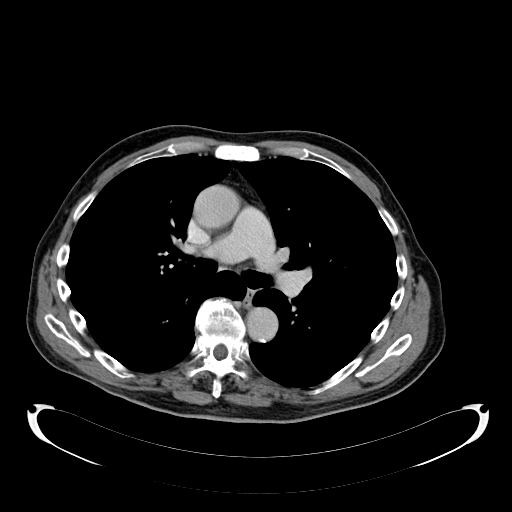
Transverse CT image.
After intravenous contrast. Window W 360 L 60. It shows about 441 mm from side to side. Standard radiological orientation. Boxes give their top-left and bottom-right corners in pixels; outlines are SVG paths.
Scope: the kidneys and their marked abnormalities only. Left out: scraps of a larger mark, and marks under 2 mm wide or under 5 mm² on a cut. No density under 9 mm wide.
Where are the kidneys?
No kidney is on this slice, which lies about 14 cm above the level of the kidneys.
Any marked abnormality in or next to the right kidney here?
No.
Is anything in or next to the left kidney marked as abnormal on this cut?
No.